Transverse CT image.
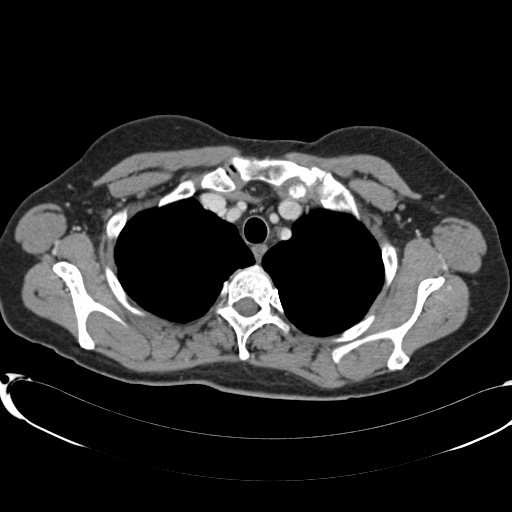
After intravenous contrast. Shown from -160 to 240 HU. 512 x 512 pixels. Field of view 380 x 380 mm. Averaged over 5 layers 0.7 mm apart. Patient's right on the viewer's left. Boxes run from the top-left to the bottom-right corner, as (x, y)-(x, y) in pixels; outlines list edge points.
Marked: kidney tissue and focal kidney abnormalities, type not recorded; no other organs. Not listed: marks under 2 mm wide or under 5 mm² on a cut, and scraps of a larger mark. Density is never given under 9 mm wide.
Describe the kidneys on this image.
No kidney is on this slice, which lies about 26 cm above the level of the kidneys.